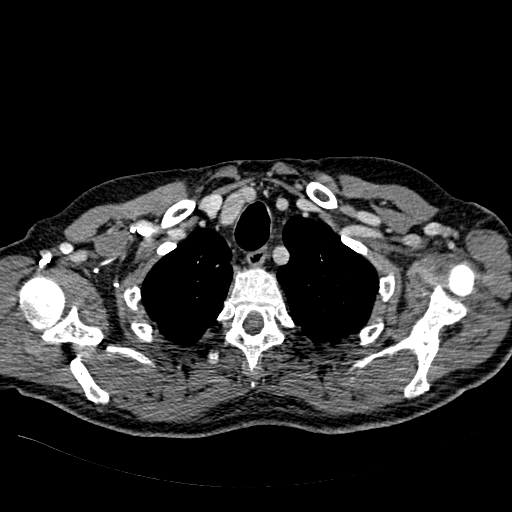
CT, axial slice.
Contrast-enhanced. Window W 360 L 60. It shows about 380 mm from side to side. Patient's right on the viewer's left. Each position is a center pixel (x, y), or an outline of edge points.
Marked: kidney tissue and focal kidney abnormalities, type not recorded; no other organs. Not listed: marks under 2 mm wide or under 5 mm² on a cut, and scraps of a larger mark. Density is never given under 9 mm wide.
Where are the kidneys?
This slice is roughly 24 cm above the level of the kidneys and shows no kidney.
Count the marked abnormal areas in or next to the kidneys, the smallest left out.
None.